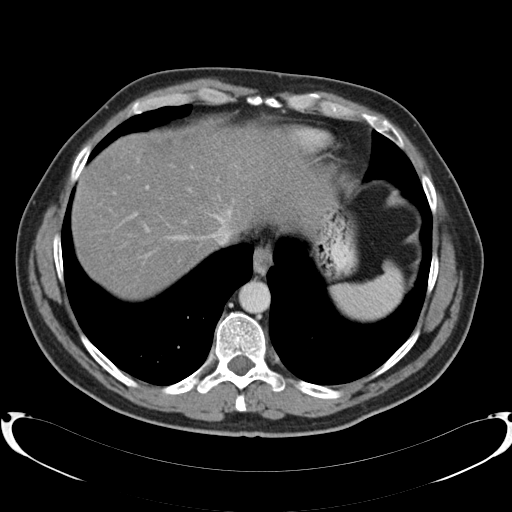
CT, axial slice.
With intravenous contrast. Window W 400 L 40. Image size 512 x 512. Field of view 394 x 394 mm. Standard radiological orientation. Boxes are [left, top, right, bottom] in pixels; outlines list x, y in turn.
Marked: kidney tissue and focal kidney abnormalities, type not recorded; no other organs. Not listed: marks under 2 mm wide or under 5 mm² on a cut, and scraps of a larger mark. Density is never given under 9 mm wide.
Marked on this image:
This slice is roughly 6 cm above the level of the kidneys and shows no kidney.